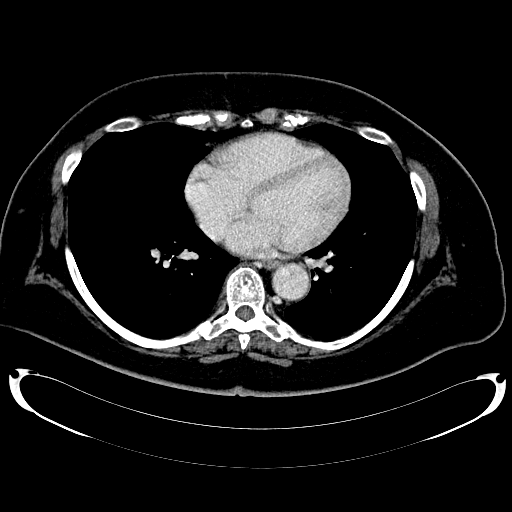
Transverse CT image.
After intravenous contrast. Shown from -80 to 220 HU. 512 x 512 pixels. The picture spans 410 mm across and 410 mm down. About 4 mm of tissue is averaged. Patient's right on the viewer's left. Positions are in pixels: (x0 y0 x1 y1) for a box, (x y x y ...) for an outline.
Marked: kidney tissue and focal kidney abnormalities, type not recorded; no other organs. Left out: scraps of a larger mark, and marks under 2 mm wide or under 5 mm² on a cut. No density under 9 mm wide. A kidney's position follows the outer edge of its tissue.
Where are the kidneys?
The slice lies above the level of the kidney, by roughly 15 cm; no kidney tissue is cut.
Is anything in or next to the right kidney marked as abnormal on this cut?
No.
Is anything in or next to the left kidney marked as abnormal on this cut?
No.